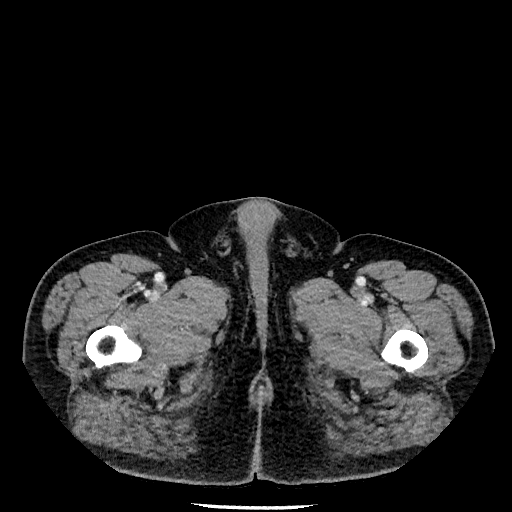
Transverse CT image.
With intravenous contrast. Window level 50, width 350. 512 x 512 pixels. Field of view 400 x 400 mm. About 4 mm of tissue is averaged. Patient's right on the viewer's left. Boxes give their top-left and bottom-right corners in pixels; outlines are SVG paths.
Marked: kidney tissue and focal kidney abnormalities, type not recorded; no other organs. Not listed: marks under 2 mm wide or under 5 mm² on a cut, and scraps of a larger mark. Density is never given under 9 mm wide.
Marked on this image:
The slice lies below the level of the kidney, by about 23 cm; no kidney tissue is cut.